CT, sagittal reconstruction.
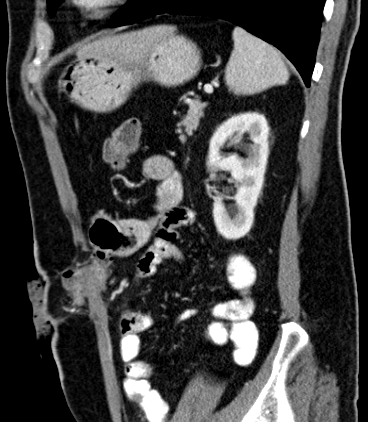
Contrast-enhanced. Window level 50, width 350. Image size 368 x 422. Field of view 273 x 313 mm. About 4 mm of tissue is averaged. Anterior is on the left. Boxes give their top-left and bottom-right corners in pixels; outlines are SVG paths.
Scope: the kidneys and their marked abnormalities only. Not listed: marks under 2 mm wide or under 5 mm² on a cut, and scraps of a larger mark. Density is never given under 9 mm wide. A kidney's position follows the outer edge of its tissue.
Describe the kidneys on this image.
Left kidney x1=204 y1=110 x2=271 y2=242.
The left kidney shows no marked focal lesion here.